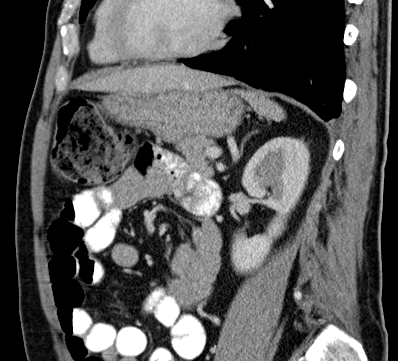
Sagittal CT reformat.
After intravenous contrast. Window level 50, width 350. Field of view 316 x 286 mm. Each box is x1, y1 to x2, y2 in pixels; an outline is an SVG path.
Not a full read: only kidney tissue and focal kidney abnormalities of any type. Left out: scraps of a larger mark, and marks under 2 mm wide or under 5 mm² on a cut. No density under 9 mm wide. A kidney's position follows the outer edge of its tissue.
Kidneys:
Left kidney tissue: outline M277 137L296 138L304 143L308 153V171L305 178L306 185L294 204L291 213L285 220L286 228L284 232L277 238L273 244V248L267 258L253 270H239L230 258L233 235L237 232H241L245 233L248 238H251L254 235L261 234L275 217L276 214L274 210L263 205V202L268 197L266 196L254 197L243 187L242 176L244 168L261 147L271 139Z.
No focal abnormality is marked in the left kidney on this image.